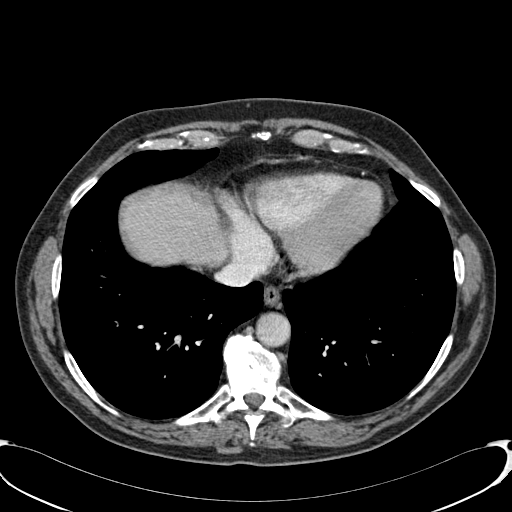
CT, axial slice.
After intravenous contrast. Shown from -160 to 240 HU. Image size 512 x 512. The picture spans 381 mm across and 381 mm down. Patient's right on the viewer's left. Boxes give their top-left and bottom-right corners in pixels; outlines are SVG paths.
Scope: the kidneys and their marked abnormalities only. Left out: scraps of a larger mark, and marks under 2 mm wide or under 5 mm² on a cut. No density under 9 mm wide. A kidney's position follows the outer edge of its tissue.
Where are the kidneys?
The slice lies above the level of the kidneys, by about 9 cm; no kidney tissue is cut.
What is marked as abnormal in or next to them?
None.